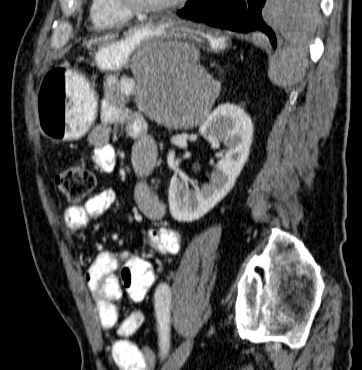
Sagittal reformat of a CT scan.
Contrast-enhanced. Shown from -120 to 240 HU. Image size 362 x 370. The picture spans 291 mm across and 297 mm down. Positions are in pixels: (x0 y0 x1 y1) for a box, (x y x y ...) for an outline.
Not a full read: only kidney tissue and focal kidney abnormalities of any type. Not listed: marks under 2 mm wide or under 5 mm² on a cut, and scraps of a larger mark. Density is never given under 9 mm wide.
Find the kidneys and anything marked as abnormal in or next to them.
Left kidney tissue: outline (222 103 233 103 243 108 248 117 252 120 254 131 247 161 236 180 235 185 223 200 210 209 205 215 199 219 188 222 180 222 172 217 170 207 168 204 167 194 169 191 169 183 171 180 171 176 177 176 183 184 189 189 197 189 203 183 209 180 213 168 226 154 226 142 225 140 219 146 214 147 206 140 207 134 201 133 199 129 211 112).
The left kidney shows no marked lesion here.